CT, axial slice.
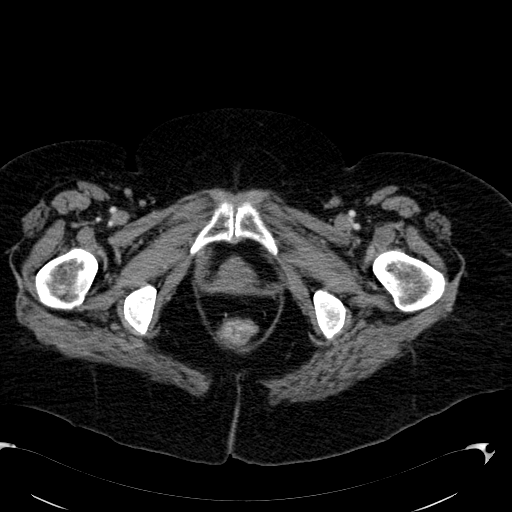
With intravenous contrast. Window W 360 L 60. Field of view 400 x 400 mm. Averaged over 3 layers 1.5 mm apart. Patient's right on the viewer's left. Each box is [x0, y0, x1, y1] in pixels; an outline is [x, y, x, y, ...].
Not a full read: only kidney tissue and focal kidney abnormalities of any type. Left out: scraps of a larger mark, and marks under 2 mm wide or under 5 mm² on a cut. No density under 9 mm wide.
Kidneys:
This slice is roughly 21 cm below the level of the kidneys and shows no kidney.